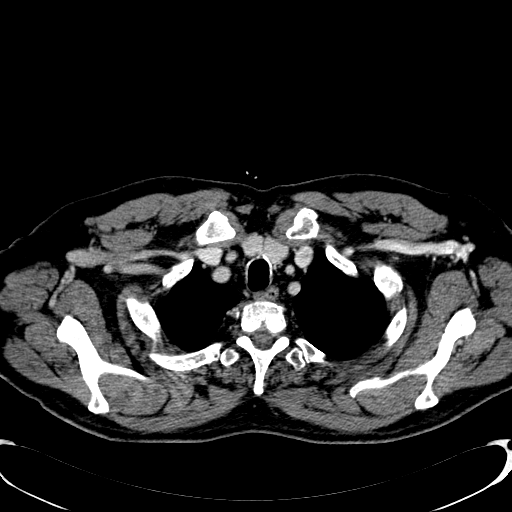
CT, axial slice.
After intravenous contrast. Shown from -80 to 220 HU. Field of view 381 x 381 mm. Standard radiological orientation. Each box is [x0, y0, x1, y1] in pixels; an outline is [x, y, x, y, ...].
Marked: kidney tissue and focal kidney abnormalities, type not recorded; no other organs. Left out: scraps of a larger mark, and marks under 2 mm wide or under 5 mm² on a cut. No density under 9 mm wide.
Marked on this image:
No kidney is on this slice, which lies about 27 cm above the level of the kidneys.